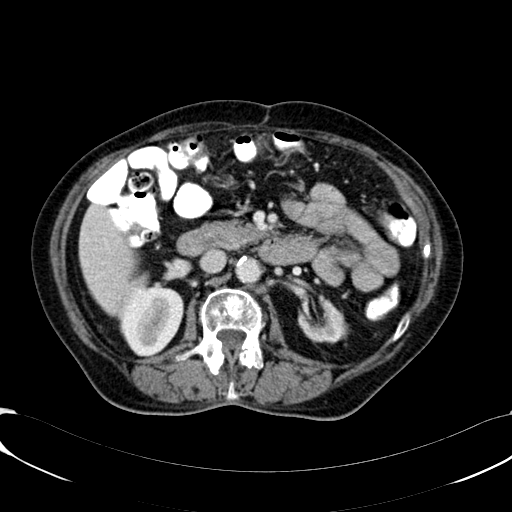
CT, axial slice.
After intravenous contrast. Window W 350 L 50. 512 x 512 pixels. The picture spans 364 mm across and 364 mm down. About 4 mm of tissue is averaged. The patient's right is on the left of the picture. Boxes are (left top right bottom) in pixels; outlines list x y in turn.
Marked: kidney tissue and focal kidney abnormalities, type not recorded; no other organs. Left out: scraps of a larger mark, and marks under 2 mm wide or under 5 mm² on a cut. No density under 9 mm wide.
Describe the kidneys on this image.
Right kidney tissue: (120 273 185 359), at the level of its upper third. The left renal parenchyma is at (296 298 347 344).
No focal abnormality is marked in either kidney on this image.